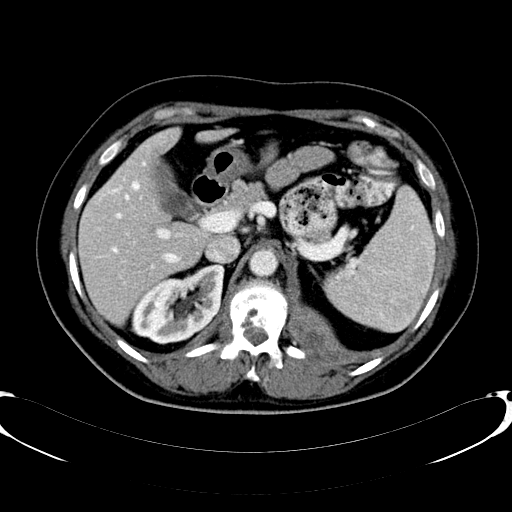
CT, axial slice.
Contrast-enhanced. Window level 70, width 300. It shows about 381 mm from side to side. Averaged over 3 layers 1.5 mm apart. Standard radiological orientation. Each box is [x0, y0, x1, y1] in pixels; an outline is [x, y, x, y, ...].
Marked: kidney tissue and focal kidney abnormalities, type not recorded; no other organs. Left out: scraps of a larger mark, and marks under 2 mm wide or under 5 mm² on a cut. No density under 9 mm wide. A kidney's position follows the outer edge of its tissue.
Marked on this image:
Right kidney [131, 263, 226, 346]. No left kidney on this image.
The right kidney shows no marked lesion here.